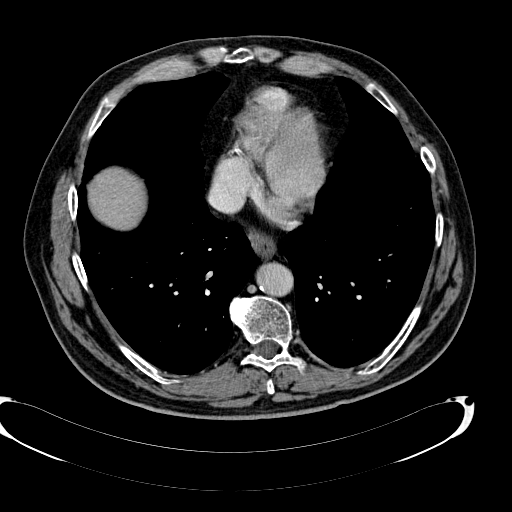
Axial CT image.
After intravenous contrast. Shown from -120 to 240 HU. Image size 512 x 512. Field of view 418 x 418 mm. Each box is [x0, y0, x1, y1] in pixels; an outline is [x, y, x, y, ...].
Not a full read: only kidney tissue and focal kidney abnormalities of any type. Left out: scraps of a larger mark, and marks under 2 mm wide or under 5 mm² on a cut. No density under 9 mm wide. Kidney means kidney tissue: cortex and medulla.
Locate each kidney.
This slice is about 9 cm above the level of the kidneys and shows no kidney.
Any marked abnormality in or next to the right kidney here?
No.
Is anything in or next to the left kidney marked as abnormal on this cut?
No.